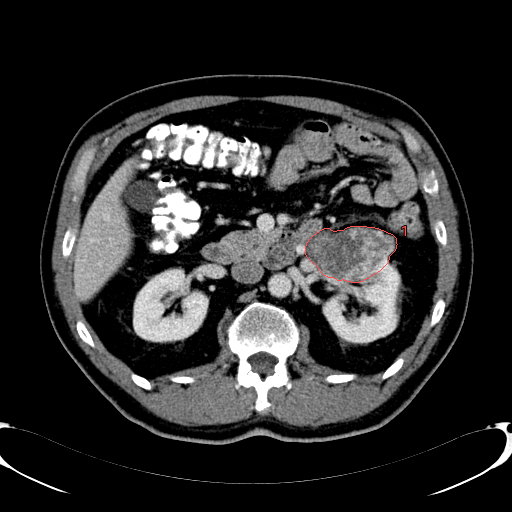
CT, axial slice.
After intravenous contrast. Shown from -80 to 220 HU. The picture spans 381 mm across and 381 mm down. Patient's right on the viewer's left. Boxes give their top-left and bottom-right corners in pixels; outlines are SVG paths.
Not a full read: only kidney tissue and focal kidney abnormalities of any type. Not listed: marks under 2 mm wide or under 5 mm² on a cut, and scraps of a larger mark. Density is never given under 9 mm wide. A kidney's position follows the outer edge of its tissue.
The right renal parenchyma is at x1=130 y1=267 x2=210 y2=343. Left kidney tissue: outline M386 263L399 274L400 277V286L397 293V325L395 331L390 335L382 339L373 341L371 343H350L342 339L332 329L324 315L325 303L330 298L335 296H346L343 313L349 320H355L363 316H370L374 312V308L367 301L364 293V283L368 284L370 282L363 280L379 270Z.
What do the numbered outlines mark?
1. Lesion of the left kidney, anterior part, 66 x 40 mm, attenuation near 70 HU, darker than the nearby kidney tissue (about 120 HU).